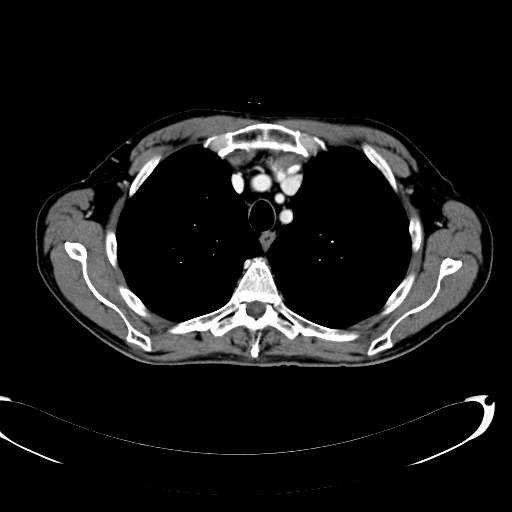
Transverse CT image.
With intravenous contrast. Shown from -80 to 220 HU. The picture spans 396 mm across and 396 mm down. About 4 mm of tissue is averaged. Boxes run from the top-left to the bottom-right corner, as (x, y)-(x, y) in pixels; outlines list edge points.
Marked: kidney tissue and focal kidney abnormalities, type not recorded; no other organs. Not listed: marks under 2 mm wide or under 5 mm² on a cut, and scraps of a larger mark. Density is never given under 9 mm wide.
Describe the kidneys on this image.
No kidney is on this slice, which lies roughly 21 cm above the level of the kidney.